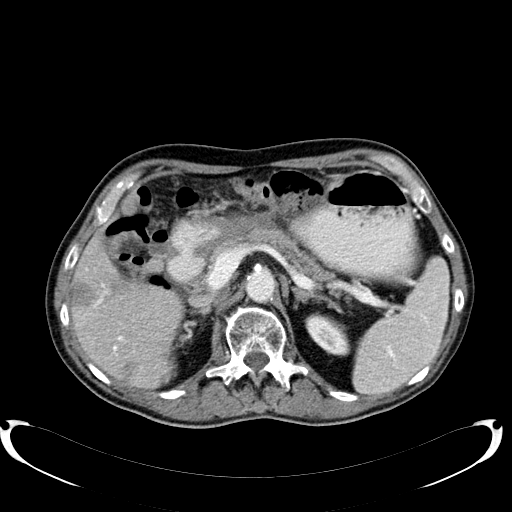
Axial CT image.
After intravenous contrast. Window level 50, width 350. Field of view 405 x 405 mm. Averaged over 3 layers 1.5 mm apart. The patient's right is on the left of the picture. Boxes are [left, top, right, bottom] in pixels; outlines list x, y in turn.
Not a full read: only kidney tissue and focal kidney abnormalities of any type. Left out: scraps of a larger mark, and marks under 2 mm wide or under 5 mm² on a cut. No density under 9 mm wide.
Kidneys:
No right kidney on this image. Left kidney [305, 314, 351, 357], at the level of its upper third.
No focal abnormality is marked in the left kidney on this image.